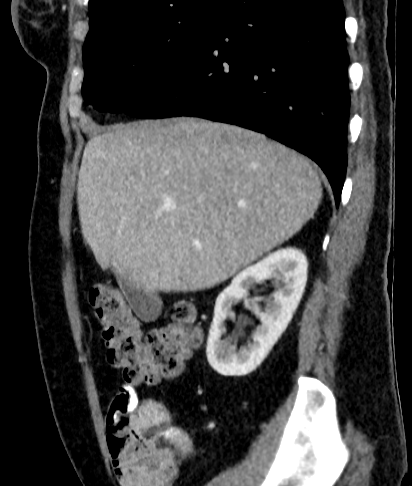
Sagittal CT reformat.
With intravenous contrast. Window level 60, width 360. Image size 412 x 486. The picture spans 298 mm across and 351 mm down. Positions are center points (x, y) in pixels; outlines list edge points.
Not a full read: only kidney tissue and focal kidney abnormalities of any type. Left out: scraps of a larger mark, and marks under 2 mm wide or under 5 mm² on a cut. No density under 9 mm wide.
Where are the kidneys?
Right kidney tissue: outline (284, 248) (296, 249) (308, 261) (305, 287) (287, 326) (272, 348) (253, 371) (241, 376) (229, 376) (221, 374) (209, 363) (206, 353) (209, 332) (215, 313) (216, 300) (237, 275) (273, 253).
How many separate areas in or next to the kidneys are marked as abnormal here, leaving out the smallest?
None.
No focal abnormality is marked in the right kidney on this image.